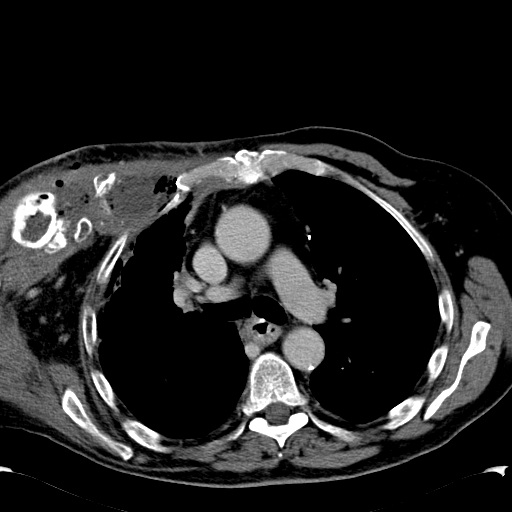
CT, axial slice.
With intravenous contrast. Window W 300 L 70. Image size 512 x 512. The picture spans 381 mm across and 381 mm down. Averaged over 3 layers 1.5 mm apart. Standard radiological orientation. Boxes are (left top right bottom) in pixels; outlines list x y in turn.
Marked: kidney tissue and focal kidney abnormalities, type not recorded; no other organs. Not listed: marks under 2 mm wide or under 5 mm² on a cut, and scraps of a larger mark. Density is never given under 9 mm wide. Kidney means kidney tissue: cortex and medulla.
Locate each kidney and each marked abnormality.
This slice is roughly 16 cm above the level of the kidneys and shows no kidney.